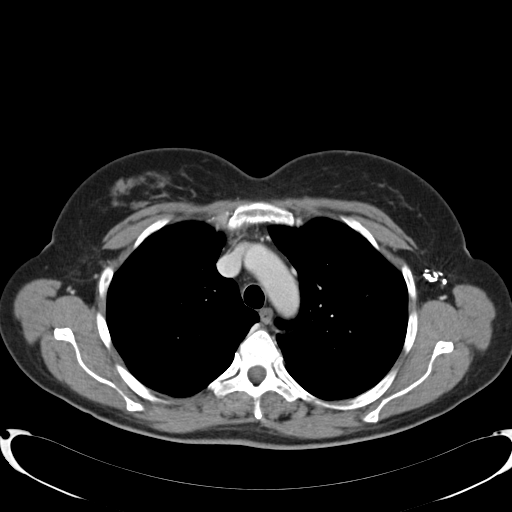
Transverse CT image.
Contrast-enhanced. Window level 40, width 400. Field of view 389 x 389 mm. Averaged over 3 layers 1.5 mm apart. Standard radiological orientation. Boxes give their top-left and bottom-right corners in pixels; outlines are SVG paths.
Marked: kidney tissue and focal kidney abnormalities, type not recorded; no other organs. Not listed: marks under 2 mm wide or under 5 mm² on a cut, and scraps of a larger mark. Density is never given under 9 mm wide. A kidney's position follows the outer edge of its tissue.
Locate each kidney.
The slice lies above the level of the kidneys, by about 18 cm; no kidney tissue is cut.
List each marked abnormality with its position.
None.